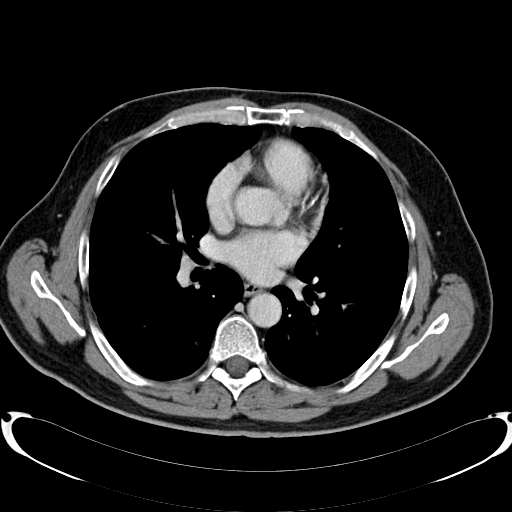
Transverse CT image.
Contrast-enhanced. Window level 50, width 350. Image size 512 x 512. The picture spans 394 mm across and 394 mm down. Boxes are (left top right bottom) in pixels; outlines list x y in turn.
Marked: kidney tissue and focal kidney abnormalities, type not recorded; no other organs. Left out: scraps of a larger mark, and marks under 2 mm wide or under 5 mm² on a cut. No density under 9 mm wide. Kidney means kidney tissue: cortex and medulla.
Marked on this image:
This slice is roughly 12 cm above the level of the kidneys and shows no kidney.